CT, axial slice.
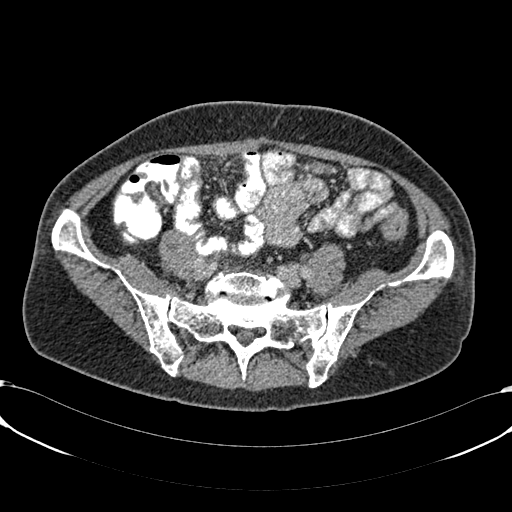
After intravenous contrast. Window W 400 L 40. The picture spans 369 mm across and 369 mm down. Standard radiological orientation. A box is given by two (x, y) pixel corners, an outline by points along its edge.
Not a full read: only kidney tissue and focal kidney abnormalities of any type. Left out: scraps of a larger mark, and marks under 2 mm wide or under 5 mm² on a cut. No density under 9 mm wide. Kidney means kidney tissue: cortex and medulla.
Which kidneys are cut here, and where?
This slice is about 7 cm below the level of the kidneys and shows no kidney.
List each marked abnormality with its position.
None.